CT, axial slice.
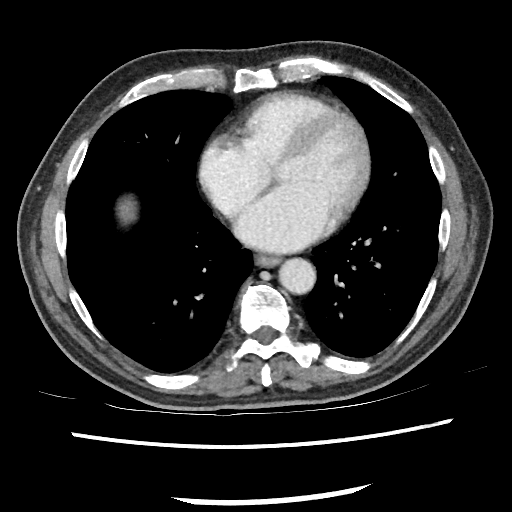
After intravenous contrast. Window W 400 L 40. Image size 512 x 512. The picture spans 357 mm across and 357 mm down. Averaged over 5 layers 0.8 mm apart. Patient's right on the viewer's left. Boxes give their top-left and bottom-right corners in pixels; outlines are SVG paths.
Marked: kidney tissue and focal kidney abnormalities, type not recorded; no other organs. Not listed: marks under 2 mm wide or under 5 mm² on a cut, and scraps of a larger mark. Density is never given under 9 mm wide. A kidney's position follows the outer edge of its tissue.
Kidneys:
This slice is roughly 8 cm above the level of the kidneys and shows no kidney.